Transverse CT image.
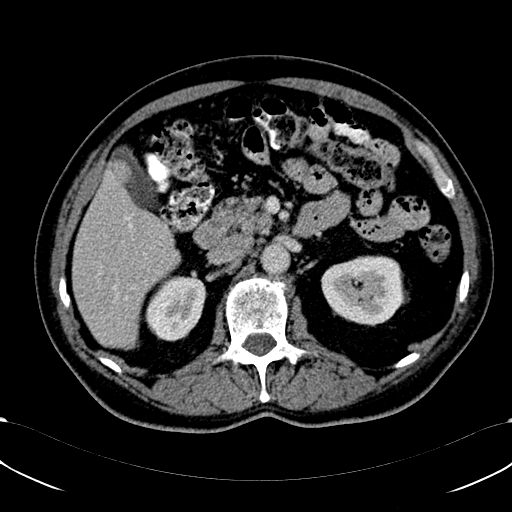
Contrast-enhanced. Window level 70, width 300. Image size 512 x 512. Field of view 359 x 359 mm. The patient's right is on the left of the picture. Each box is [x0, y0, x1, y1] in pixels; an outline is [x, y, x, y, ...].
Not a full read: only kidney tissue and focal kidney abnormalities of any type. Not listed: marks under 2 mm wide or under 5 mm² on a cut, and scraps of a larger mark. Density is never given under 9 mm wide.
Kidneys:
The right renal parenchyma is at [146, 276, 207, 341], cut through its upper pole. Left kidney tissue: [320, 255, 406, 327]; the slice crosses its upper pole.
No focal abnormality is marked in either kidney on this image.